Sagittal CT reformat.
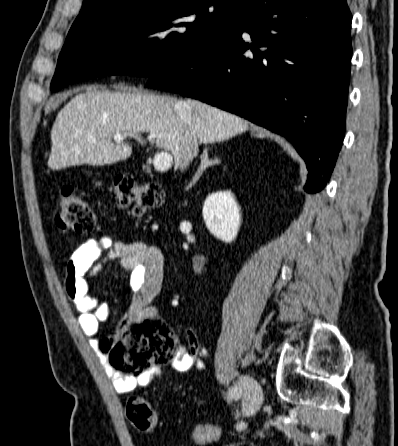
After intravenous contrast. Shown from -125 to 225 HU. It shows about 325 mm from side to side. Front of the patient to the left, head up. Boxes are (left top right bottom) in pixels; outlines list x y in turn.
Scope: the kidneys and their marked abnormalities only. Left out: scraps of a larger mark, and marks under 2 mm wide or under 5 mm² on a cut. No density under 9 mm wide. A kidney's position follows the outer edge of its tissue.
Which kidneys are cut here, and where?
Right kidney (201 187 244 245).
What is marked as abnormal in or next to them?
The right kidney shows no marked abnormality here.